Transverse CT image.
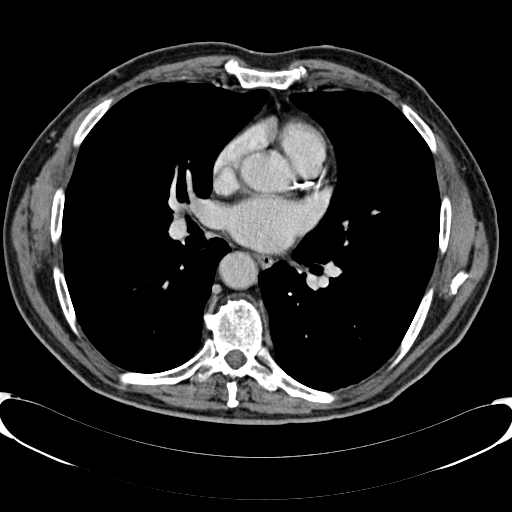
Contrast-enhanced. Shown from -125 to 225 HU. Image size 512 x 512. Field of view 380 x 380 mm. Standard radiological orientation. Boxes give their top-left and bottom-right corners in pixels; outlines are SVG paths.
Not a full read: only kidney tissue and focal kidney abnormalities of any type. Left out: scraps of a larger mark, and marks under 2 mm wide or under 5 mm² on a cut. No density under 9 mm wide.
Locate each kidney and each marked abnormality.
No kidney is on this slice, which lies roughly 13 cm above the level of the kidneys.